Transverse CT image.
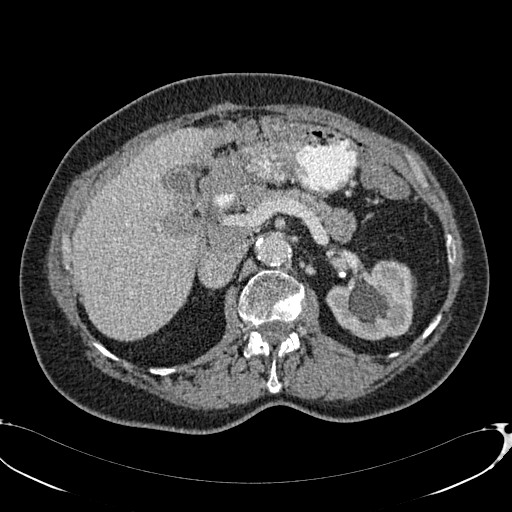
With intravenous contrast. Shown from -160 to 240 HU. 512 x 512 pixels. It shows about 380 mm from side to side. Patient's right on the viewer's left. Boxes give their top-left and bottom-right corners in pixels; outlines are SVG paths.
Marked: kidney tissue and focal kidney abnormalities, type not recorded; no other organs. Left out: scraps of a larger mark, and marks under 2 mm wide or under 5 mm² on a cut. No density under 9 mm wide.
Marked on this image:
No right kidney on this image. Left kidney x1=325 y1=259 x2=415 y2=342.
The left kidney shows no marked focal lesion here.